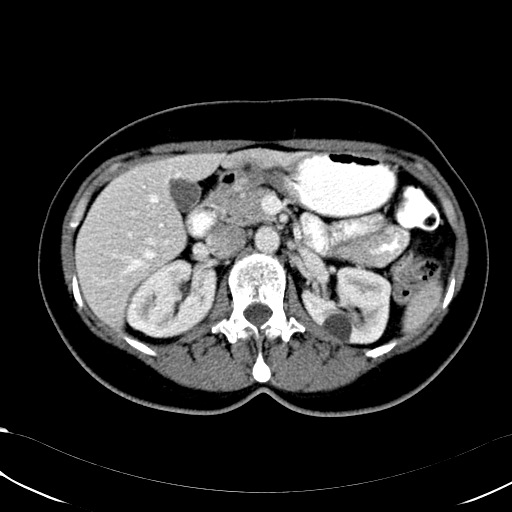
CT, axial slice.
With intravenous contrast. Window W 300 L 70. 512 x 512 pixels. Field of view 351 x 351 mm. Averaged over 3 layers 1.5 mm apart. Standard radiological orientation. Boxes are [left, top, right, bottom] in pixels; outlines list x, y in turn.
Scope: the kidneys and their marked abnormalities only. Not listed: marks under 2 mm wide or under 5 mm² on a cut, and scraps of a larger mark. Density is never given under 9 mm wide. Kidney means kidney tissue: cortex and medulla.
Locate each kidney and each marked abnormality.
Right kidney tissue: [126, 259, 218, 340]; the slice crosses its middle third. Left kidney tissue: in two parts, outline [304, 291, 311, 291, 330, 302, 332, 302, 335, 307, 341, 313, 329, 316, 321, 325, 310, 316, 304, 305, 302, 297] and outline [347, 267, 363, 269, 368, 272, 372, 272, 379, 275, 385, 279, 391, 286, 391, 293, 389, 296, 389, 314, 388, 321, 386, 323, 386, 328, 381, 337, 370, 344, 356, 345, 348, 342, 352, 334, 352, 326, 349, 319, 342, 312, 345, 311, 348, 307, 339, 293, 336, 279, 338, 271, 340, 269, 345, 269], at the level of its middle third.
22 by 18 mm focal lesion of the left kidney, posteromedial part, at [321, 313, 353, 343]; average density 5 HU, near water density.
No focal abnormality is marked in the right kidney on this image.